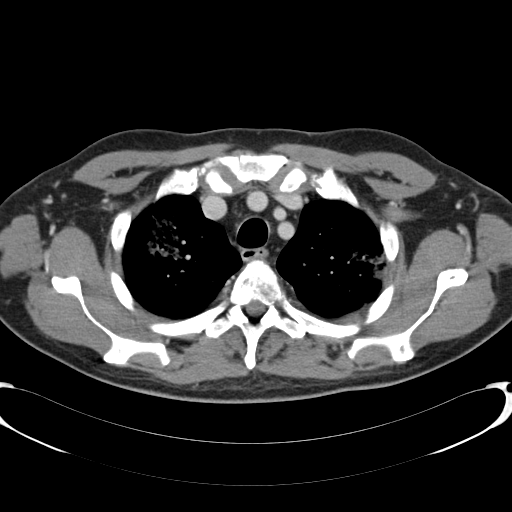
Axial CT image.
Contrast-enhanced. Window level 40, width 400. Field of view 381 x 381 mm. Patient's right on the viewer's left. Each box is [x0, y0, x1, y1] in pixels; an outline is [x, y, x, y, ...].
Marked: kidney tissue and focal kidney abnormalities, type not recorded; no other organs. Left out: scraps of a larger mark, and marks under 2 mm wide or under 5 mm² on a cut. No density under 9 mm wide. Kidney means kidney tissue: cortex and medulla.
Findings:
The slice lies above the level of the kidneys, by roughly 20 cm; no kidney tissue is cut.